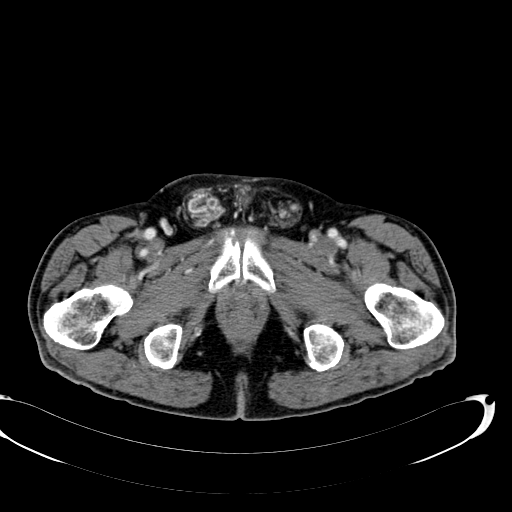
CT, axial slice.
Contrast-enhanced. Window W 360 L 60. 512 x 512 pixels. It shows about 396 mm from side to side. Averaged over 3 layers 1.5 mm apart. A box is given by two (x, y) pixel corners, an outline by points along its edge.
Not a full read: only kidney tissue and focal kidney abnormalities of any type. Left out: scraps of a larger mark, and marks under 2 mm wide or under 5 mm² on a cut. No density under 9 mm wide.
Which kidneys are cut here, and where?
No kidney is on this slice, which lies about 20 cm below the level of the kidney.
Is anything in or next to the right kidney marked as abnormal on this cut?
No.
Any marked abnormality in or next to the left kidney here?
No.